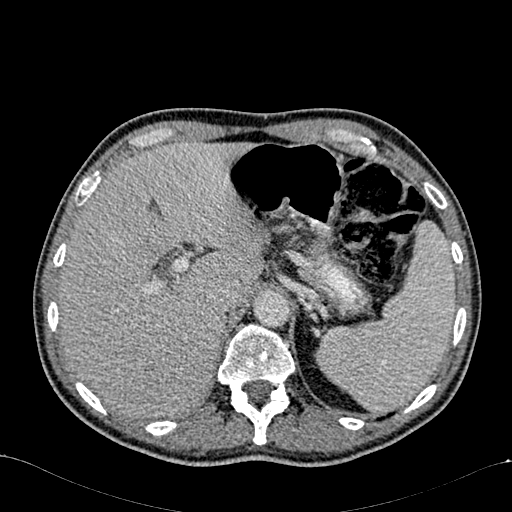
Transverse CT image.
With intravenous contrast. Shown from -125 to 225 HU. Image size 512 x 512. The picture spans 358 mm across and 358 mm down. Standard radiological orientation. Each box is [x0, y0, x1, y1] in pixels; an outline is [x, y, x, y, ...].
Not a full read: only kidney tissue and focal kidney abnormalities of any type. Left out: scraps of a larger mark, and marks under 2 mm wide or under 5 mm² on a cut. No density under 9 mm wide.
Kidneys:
This slice is less than 3 cm above the level of the kidney and shows no kidney.